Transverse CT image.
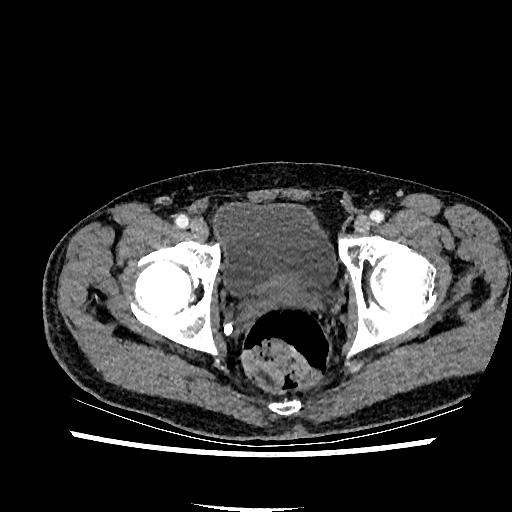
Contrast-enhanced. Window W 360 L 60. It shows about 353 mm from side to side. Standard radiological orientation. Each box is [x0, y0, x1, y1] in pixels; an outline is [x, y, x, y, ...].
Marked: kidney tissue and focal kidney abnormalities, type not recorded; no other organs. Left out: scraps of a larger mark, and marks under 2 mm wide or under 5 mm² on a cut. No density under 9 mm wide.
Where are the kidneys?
The slice lies below the level of the kidneys, by roughly 18 cm; no kidney tissue is cut.
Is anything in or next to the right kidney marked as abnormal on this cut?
No.
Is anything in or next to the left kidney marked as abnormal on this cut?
No.